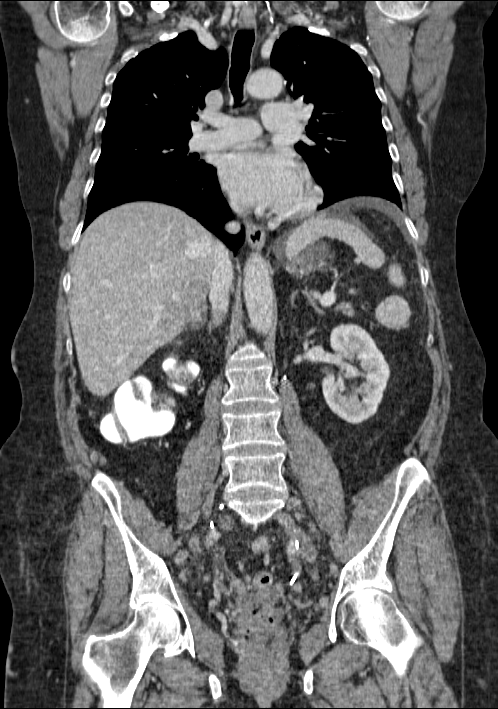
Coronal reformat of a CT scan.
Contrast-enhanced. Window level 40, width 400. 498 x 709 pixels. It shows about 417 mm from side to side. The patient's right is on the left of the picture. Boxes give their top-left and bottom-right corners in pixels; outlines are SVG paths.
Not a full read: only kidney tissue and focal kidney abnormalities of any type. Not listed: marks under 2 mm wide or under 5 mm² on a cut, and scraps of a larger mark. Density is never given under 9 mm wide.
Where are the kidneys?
No right kidney on this image. Left kidney tissue: outline M340 324H357L363 328L374 340L377 348L385 357L389 367V379L387 382L385 392L383 393L381 403L373 417H371L367 421H364L362 424H350L335 414L326 403L323 392L324 378L328 374H331L338 380L340 389L345 396L350 399H361L363 396L362 393L358 390L366 380V372L361 364L355 359L352 361L345 360L334 351L331 346V331L333 328Z.
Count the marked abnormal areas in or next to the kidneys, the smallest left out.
None to list on this cut.